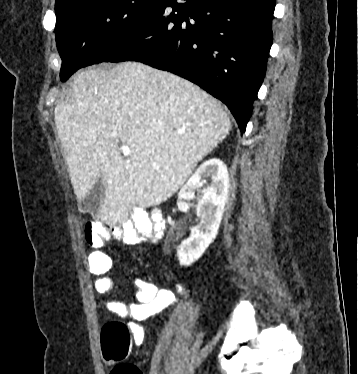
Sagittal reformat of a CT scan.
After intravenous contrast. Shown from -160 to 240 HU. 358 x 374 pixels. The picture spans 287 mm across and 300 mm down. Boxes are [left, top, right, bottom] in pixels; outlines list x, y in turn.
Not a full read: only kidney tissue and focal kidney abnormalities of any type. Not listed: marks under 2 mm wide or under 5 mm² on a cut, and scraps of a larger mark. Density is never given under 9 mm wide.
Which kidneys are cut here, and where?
Right kidney tissue: outline [212, 158, 220, 159, 227, 166, 230, 177, 229, 195, 227, 198, 226, 205, 222, 212, 222, 220, 218, 227, 218, 234, 216, 238, 198, 259, 183, 266, 180, 264, 181, 259, 177, 255, 178, 245, 189, 237, 189, 234, 193, 229, 193, 222, 197, 218, 195, 214, 196, 207, 203, 196, 203, 192, 210, 183, 210, 179, 209, 178, 207, 180, 203, 180, 202, 185, 198, 186, 194, 196, 190, 200, 182, 200, 178, 196, 178, 193, 183, 185, 203, 162].
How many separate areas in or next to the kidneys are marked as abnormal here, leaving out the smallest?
None.
No focal abnormality is marked in the right kidney on this image.